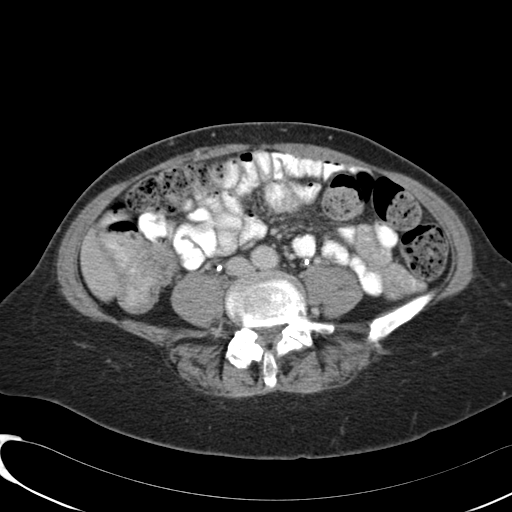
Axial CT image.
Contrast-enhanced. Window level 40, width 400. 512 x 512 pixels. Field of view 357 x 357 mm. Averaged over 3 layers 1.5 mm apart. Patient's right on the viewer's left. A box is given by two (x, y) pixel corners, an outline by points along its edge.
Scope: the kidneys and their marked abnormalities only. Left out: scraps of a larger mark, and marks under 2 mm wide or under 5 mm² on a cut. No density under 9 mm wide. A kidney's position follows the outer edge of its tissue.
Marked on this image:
No kidney is on this slice, which lies about 3 cm below the level of the kidneys.